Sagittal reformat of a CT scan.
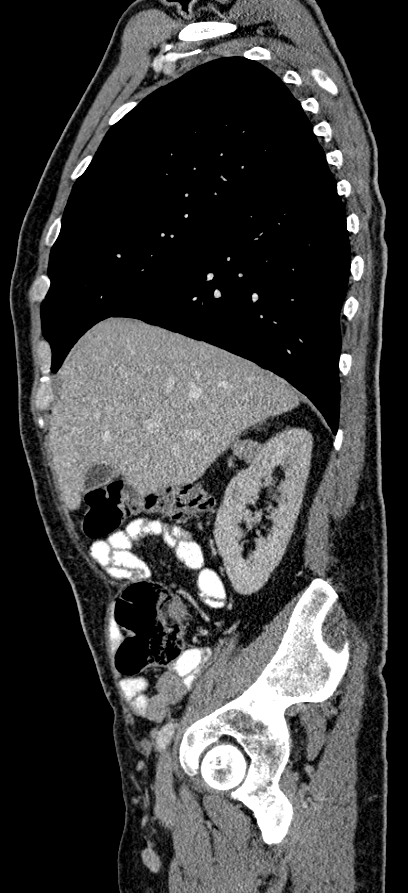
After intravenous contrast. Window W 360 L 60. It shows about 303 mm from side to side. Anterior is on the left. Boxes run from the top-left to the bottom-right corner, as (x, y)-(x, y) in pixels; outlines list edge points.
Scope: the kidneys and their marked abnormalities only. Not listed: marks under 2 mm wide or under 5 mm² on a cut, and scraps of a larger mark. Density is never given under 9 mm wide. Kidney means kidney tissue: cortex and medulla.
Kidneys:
The right renal parenchyma is at (213, 426)-(315, 597).
No focal abnormality is recorded in the right kidney on this cut.